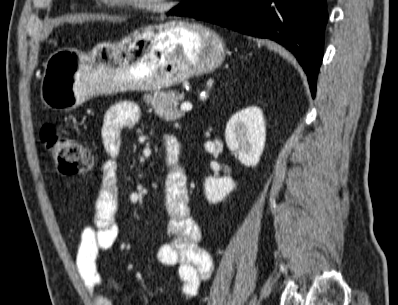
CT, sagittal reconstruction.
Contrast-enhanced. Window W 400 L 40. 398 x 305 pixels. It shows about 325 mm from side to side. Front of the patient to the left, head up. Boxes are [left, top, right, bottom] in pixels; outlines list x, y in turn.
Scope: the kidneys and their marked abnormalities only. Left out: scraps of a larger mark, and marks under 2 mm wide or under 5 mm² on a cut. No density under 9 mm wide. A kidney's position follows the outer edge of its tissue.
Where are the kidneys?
Left kidney tissue: in two parts, outline [209, 175, 214, 175, 216, 178, 223, 178, 225, 176, 230, 176, 236, 182, 234, 189, 228, 194, 227, 197, 217, 204, 212, 204, 205, 196, 204, 184, 205, 179] and outline [250, 105, 255, 105, 258, 107, 263, 113, 265, 119, 265, 145, 260, 160, 254, 167, 247, 167, 238, 160, 238, 156, 236, 154, 233, 154, 230, 148, 228, 147, 225, 133, 228, 120, 231, 118, 231, 116, 235, 112, 238, 112].
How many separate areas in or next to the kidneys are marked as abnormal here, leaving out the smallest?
None.
No focal abnormality is marked in the left kidney on this image.